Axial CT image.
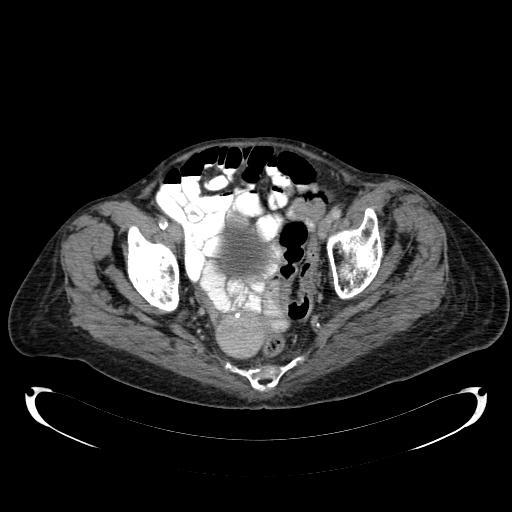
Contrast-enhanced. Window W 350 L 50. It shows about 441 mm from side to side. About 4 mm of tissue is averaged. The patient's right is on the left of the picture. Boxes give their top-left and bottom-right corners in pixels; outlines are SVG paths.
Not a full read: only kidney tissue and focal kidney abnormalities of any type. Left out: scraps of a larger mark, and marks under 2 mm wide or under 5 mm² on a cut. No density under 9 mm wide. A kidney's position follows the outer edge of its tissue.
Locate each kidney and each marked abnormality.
The slice lies below the level of the kidneys, by roughly 8 cm; no kidney tissue is cut.